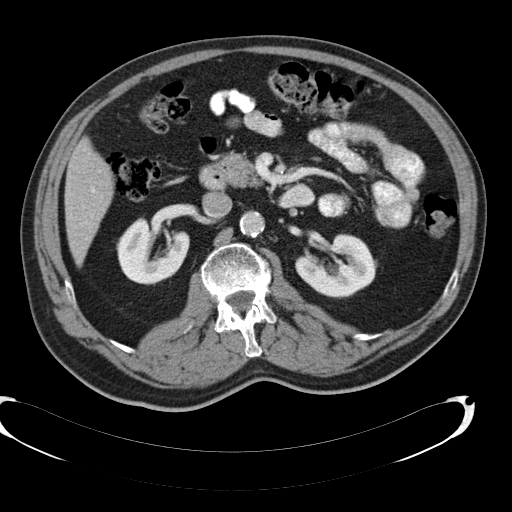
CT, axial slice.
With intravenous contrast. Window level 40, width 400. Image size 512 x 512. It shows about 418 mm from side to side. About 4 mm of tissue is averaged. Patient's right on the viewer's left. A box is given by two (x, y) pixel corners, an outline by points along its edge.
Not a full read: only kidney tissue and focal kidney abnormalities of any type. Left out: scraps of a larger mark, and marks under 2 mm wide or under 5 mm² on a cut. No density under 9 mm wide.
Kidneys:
Right kidney tissue: (117, 217)-(191, 286), at the level of its mid portion. The left renal parenchyma is at (294, 233)-(377, 300), cut through its mid portion.
No focal abnormality is marked in either kidney on this image.